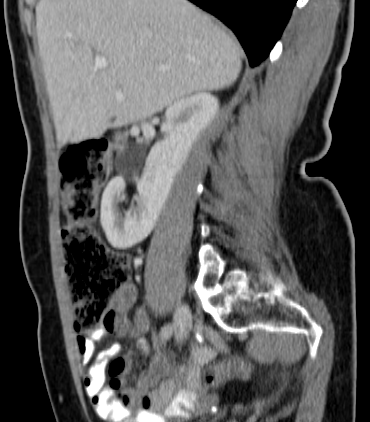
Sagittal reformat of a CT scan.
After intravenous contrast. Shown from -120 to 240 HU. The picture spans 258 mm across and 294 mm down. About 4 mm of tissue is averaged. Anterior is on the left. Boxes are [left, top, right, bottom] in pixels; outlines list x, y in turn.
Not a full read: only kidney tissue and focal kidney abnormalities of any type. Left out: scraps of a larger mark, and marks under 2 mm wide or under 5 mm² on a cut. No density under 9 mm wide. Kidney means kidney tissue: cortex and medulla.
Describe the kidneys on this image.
Right kidney [99, 90, 220, 251].
No lesion is recorded in the right kidney on this cut.